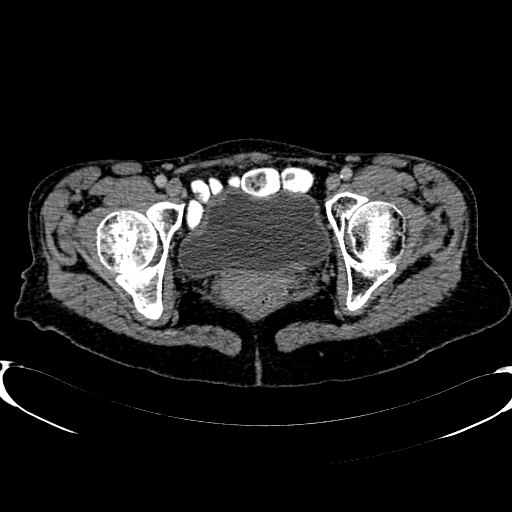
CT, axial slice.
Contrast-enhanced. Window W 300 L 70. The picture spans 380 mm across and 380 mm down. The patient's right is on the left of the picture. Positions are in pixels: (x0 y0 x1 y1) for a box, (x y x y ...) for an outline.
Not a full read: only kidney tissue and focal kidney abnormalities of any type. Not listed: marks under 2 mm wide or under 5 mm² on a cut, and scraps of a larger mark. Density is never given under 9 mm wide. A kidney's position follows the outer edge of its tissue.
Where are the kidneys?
The slice lies below the level of the kidneys, by about 15 cm; no kidney tissue is cut.
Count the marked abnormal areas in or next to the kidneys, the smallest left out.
None.